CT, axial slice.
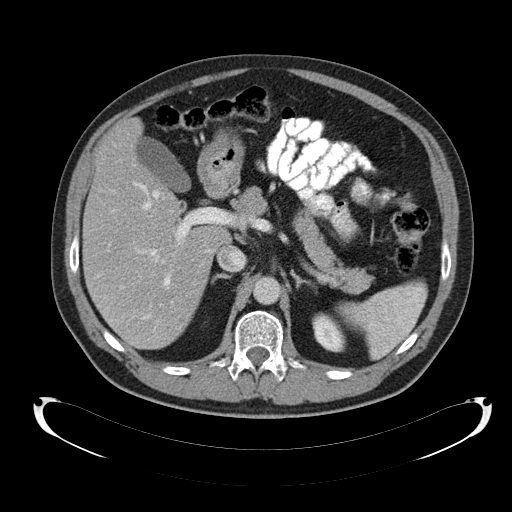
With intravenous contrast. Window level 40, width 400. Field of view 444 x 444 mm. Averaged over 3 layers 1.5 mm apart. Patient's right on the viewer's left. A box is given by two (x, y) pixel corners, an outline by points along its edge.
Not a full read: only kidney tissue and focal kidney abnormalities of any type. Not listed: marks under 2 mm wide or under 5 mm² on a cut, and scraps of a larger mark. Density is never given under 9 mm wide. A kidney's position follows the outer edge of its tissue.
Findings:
This cut lies at the very end of the right kidney. Left kidney (312, 312)-(346, 354), cut through its upper pole.
No abnormality is recorded in the left kidney on this cut.